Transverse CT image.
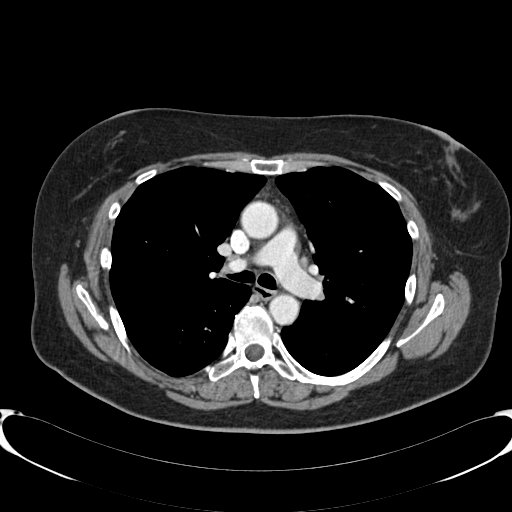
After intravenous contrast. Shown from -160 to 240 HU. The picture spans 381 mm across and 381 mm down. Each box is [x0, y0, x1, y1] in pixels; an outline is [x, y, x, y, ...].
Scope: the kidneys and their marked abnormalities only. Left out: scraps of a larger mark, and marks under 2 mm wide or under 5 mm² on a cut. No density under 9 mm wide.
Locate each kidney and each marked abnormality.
This slice is roughly 17 cm above the level of the kidneys and shows no kidney.